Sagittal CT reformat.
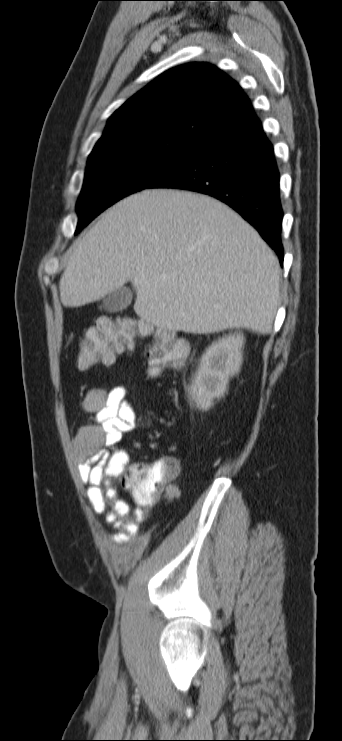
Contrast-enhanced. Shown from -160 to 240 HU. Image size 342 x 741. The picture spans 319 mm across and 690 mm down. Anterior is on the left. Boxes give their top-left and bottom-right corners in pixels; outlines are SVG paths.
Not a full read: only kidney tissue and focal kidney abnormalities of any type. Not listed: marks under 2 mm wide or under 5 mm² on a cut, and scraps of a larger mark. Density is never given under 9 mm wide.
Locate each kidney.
Right kidney tissue: outline M236 333L244 338L240 351L241 359L238 373H236L233 376L221 396L213 401L210 407L206 410H201L193 404L189 393V388L195 378L201 356L216 340Z.
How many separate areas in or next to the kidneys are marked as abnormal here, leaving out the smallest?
None.
The right kidney shows no marked abnormality here.